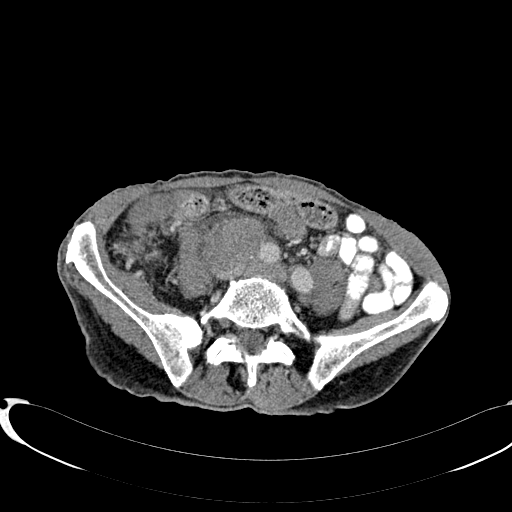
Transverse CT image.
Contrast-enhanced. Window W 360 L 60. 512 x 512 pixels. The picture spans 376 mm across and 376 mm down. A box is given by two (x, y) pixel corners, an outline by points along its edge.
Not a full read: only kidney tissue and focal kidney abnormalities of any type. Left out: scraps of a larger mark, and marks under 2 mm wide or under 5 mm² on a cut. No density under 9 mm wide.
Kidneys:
No kidney is on this slice, which lies about 6 cm below the level of the kidneys.